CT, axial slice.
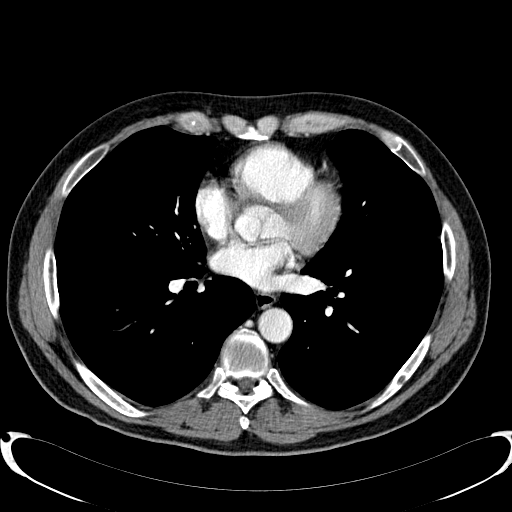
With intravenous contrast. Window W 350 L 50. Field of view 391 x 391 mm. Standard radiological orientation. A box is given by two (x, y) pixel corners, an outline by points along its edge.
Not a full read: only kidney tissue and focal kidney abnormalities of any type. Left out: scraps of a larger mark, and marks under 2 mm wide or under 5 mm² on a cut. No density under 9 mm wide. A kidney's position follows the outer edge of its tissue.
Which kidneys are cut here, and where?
The slice lies above the level of the kidney, by about 14 cm; no kidney tissue is cut.
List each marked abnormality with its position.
None.